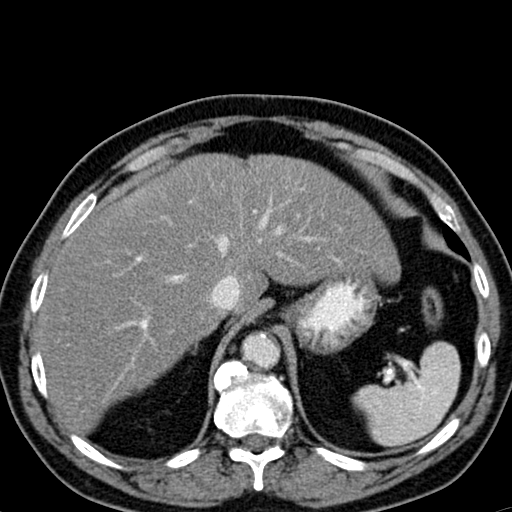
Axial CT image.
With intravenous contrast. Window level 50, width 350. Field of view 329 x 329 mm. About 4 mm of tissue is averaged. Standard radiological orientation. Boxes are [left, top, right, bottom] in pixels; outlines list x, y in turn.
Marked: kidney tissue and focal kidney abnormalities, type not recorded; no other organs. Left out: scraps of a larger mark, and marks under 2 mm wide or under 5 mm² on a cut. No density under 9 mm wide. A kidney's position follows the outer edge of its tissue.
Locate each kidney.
The slice lies above the level of the kidneys, by less than 3 cm; no kidney tissue is cut.
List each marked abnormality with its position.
None.